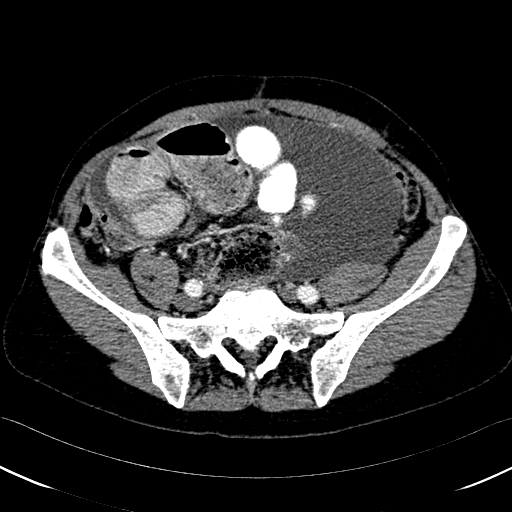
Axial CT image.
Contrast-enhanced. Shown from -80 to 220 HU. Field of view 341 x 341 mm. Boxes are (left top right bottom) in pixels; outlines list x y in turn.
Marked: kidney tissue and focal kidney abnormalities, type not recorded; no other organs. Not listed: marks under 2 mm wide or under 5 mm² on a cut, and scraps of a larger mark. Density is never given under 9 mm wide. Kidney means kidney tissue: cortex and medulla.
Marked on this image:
This slice is about 9 cm below the level of the kidneys and shows no kidney.